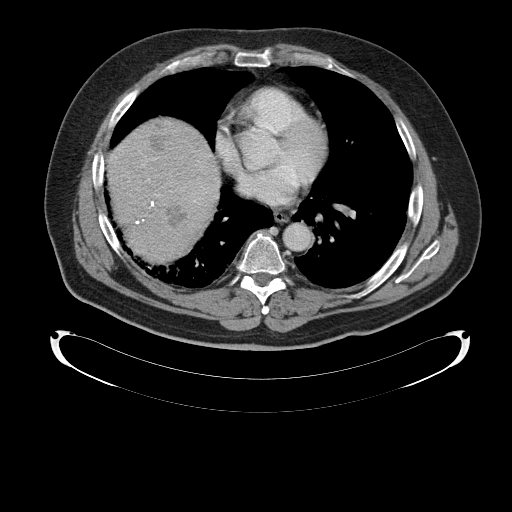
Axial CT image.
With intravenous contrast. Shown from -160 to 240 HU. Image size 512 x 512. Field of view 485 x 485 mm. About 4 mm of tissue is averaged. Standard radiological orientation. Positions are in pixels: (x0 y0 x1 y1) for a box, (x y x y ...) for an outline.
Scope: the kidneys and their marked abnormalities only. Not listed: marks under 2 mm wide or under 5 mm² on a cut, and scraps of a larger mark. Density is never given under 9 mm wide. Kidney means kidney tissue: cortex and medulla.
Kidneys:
This slice is roughly 11 cm above the level of the kidneys and shows no kidney.